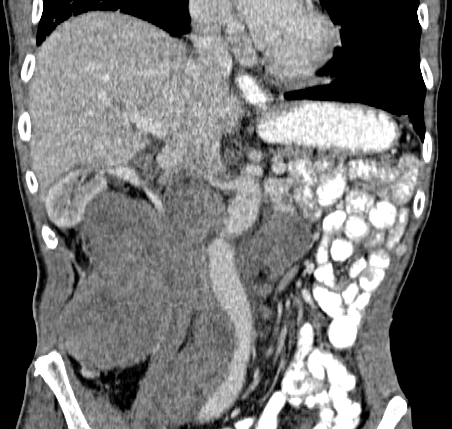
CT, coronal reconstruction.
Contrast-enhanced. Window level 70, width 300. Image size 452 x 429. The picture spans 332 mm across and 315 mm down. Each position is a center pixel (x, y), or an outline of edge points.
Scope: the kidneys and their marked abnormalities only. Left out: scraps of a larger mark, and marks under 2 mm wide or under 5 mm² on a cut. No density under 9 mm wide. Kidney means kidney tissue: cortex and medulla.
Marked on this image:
Right kidney tissue: outline (71, 170) (85, 170) (85, 176) (88, 180) (95, 170) (106, 170) (107, 188) (104, 194) (95, 198) (90, 203) (87, 212) (84, 214) (85, 216) (81, 220) (81, 223) (75, 229) (64, 231) (56, 225) (53, 225) (47, 216) (46, 193) (50, 189) (52, 184) (63, 176) (66, 172). No left kidney on this image.
The right kidney shows no marked focal abnormality here.